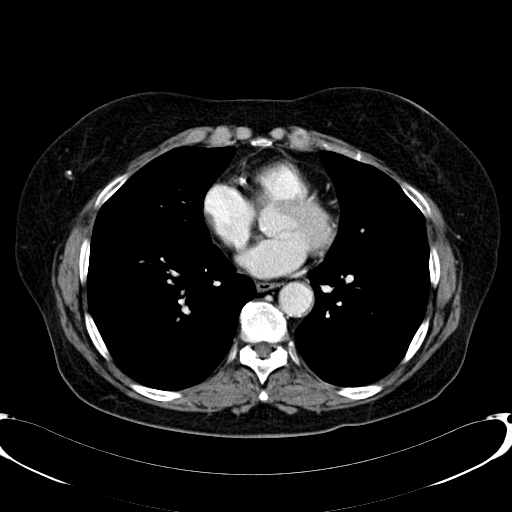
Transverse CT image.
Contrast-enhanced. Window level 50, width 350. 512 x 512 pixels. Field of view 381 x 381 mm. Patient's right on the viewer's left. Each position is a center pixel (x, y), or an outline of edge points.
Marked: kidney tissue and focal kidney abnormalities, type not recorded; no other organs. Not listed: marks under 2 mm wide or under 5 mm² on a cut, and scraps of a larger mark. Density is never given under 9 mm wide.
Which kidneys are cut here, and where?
No kidney is on this slice, which lies roughly 9 cm above the level of the kidney.
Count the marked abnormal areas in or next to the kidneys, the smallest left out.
None.